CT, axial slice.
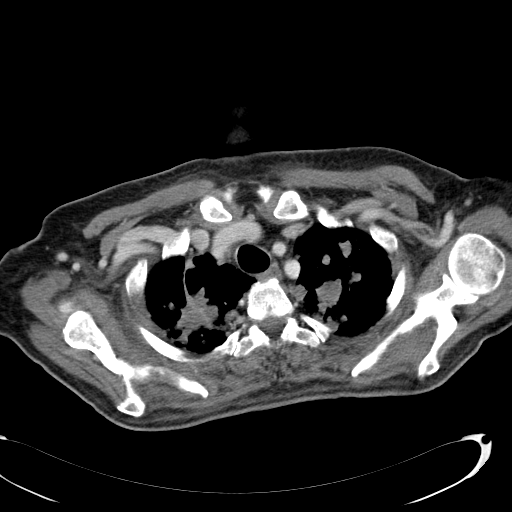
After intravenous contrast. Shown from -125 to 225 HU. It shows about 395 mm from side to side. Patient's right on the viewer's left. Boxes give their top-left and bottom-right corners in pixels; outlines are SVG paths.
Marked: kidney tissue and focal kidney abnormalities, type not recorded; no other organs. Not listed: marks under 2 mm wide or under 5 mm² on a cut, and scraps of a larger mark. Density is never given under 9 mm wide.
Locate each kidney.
The slice lies above the level of the kidneys, by about 22 cm; no kidney tissue is cut.
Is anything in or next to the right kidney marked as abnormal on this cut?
No.
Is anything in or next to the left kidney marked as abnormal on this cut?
No.